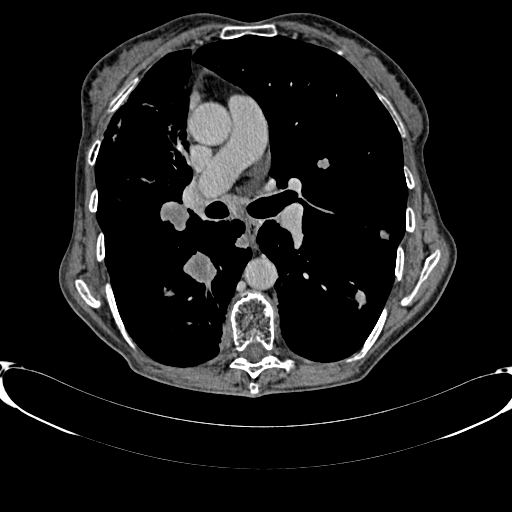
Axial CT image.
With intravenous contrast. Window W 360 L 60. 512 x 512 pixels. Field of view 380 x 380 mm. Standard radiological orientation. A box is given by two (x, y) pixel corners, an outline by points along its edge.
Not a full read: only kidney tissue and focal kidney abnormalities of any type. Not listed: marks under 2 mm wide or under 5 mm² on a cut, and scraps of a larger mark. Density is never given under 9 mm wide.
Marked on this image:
The slice lies above the level of the kidneys, by roughly 10 cm; no kidney tissue is cut.